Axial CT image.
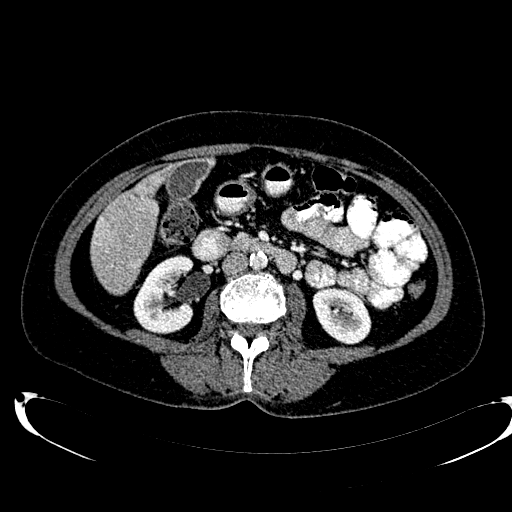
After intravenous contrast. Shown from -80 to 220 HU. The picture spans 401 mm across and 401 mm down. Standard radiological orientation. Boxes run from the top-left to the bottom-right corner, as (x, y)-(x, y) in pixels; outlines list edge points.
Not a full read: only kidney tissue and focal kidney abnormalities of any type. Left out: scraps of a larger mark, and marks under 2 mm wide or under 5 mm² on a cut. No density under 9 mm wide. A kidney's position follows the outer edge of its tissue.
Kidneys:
Right kidney tissue: outline (173, 257) (187, 257) (189, 259) (190, 258) (192, 267) (191, 270) (188, 269) (167, 291) (160, 295) (160, 303) (163, 308) (169, 312) (176, 310) (184, 304) (188, 304) (193, 308) (192, 319) (184, 327) (182, 327) (175, 333) (154, 333) (146, 329) (134, 314) (134, 303) (152, 271) (157, 266); the slice crosses its interpolar region. Left kidney tissue: outline (325, 289) (342, 289) (355, 294) (362, 300) (368, 310) (371, 320) (371, 330) (362, 341) (357, 343) (345, 343) (331, 336) (322, 326) (314, 307) (314, 297) (318, 292), at the level of its lower pole.
No abnormality is recorded in either kidney on this cut.